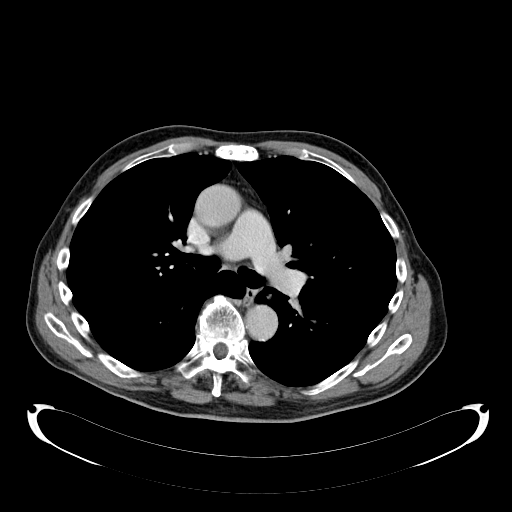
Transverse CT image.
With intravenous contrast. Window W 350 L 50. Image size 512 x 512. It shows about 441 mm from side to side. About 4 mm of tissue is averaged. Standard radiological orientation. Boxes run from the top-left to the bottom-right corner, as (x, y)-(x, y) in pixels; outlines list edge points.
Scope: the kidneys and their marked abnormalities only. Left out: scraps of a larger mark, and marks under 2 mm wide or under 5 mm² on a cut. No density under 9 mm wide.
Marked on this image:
The slice lies above the level of the kidneys, by roughly 15 cm; no kidney tissue is cut.